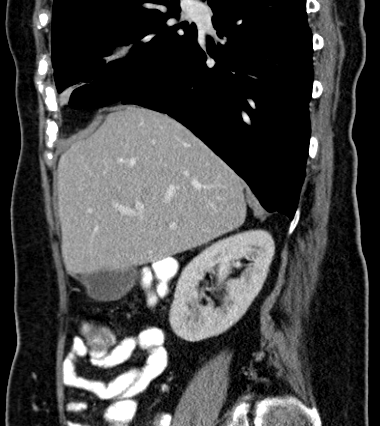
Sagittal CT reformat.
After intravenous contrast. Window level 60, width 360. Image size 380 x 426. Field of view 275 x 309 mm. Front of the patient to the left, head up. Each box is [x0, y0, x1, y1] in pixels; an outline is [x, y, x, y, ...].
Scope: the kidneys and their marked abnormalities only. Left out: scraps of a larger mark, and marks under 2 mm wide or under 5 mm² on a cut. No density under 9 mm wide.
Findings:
The right renal parenchyma is at [168, 228, 277, 344].